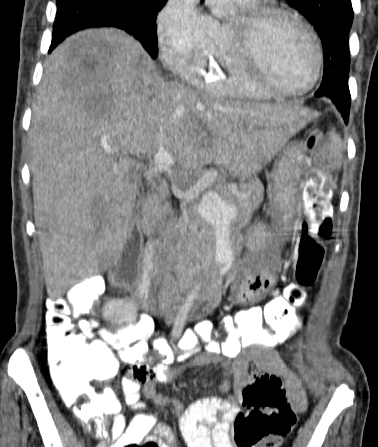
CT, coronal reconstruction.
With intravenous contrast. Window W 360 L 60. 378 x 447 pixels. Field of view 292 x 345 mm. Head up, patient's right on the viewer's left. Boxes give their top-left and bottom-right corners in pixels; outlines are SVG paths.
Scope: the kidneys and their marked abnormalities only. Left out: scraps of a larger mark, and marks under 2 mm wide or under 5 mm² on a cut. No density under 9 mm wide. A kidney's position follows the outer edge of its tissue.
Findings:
Right kidney tissue: outline M114 299L119 301H130L134 305L136 308L137 318L133 320L132 325H118L116 323H112L110 319L106 318V308L108 306V304Z. The left kidney is not seen on this cut.
No focal abnormality is recorded in the right kidney on this cut.